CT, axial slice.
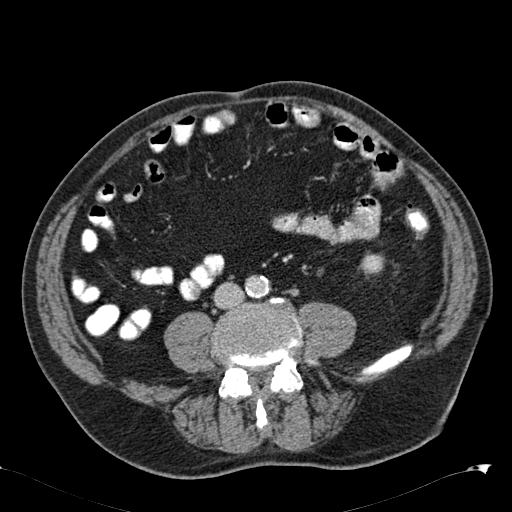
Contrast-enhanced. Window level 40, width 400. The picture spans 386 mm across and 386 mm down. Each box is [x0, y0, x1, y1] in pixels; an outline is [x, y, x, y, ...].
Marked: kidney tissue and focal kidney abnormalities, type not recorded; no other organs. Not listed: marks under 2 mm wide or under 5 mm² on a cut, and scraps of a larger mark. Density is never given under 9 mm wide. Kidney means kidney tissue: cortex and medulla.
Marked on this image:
The right kidney is not seen on this cut. Left kidney tissue: outline [367, 253, 375, 253, 376, 255, 381, 255, 383, 257, 384, 259, 383, 267, 380, 271, 380, 273, 366, 274, 362, 271, 361, 269, 362, 259, 363, 256, 366, 255]; the slice crosses its lower pole.
The left kidney shows no marked focal abnormality here.